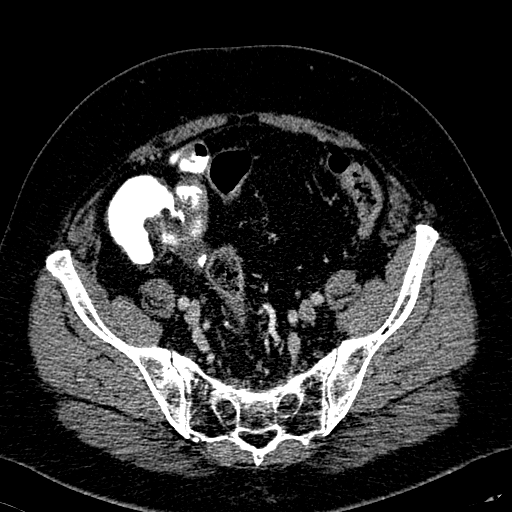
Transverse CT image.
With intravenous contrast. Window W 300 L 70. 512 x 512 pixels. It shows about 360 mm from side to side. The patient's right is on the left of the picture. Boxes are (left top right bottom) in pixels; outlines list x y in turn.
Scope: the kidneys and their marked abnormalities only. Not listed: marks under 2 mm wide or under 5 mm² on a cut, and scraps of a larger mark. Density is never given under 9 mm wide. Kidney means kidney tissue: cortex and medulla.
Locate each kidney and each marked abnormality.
The slice lies below the level of the kidneys, by about 10 cm; no kidney tissue is cut.